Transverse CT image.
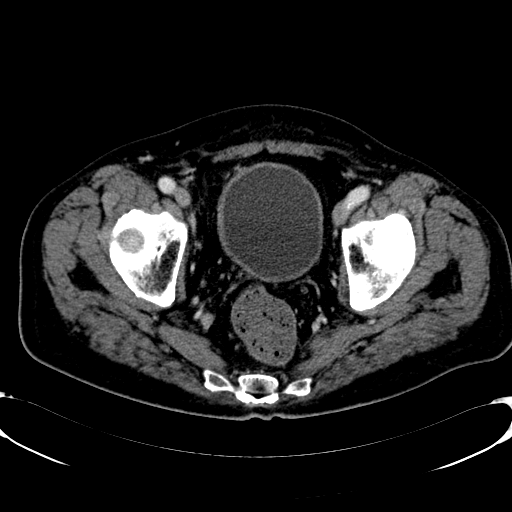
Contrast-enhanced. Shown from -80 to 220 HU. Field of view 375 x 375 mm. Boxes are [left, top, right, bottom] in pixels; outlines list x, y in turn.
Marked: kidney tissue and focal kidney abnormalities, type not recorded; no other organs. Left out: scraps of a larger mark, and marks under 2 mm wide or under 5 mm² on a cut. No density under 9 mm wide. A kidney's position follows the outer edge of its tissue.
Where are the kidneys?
This slice is roughly 15 cm below the level of the kidneys and shows no kidney.
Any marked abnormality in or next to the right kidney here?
No.
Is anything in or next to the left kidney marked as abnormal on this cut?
No.